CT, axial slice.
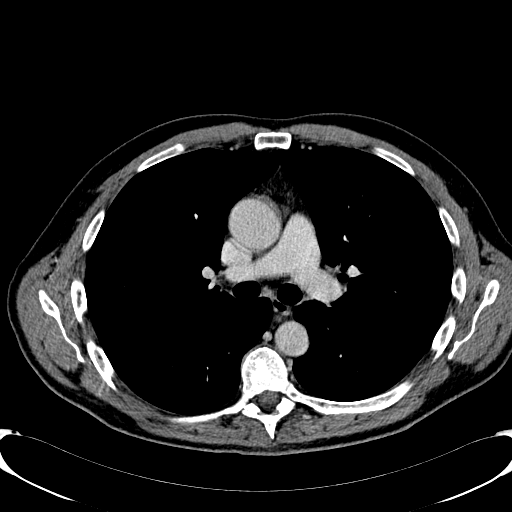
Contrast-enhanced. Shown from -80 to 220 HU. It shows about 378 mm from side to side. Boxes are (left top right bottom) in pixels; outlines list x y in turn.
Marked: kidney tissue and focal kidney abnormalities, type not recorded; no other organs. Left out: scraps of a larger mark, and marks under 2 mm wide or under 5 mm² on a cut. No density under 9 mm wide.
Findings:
This slice is about 17 cm above the level of the kidney and shows no kidney.